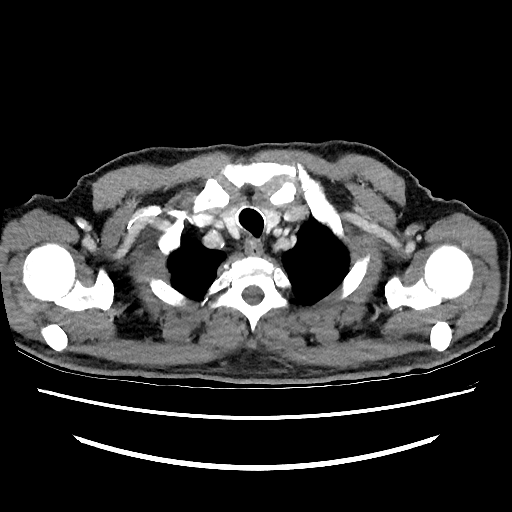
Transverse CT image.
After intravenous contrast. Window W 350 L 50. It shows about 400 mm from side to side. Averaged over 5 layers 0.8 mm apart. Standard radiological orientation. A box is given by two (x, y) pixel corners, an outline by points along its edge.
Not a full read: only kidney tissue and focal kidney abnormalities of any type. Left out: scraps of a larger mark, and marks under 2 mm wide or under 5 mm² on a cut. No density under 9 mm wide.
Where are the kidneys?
This slice is roughly 22 cm above the level of the kidneys and shows no kidney.
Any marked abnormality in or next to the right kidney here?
No.
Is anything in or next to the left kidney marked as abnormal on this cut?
No.